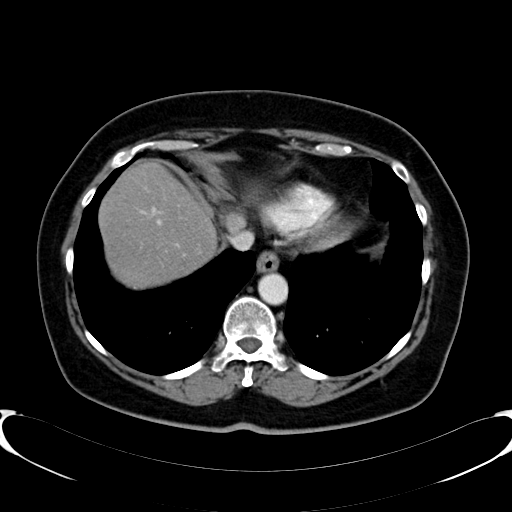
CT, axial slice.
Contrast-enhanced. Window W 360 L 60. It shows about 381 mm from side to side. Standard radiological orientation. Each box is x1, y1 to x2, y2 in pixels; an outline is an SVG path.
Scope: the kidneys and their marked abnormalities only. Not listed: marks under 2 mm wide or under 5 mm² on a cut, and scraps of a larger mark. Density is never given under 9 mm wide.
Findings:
No kidney is on this slice, which lies about 6 cm above the level of the kidneys.